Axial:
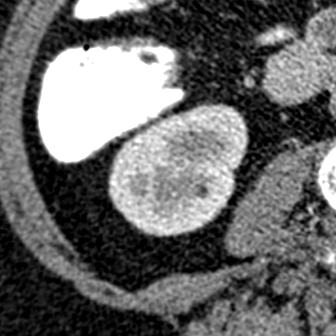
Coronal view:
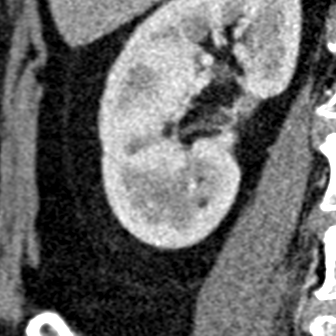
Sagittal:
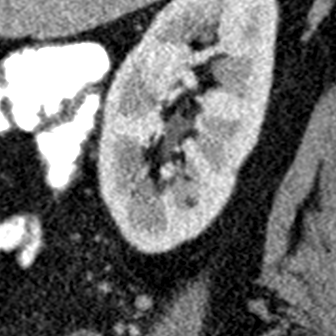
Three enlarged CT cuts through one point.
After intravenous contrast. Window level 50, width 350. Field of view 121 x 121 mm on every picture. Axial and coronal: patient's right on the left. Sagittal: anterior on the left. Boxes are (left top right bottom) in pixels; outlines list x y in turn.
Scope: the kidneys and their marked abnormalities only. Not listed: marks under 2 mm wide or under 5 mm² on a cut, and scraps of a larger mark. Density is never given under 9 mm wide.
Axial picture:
Right kidney tissue: (106 104 250 237), cut through its lower pole.
The right kidney has an abnormality of 0.6 x 0.5 cm, at (192 182 210 201).
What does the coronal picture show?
The right renal parenchyma is at (95 0 304 252).
- 0.8 x 0.5 cm abnormality of the right kidney, lateral part, at (122 140 147 157).
- Abnormality of the right kidney, at (193 197 210 210); smaller than 5 mm in this plane.
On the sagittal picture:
Right kidney (95 0 282 257).
Right renal abnormality, at (183 197 201 210); under 5 mm on this cut.
The abnormality at (192 182 210 201) (axial), (193 197 210 210) (coronal) and (183 197 201 210) (sagittal) is one and the same: right kidney, lower pole, 5 mm wide, 5 mm deep and 3 mm tall on these cuts.